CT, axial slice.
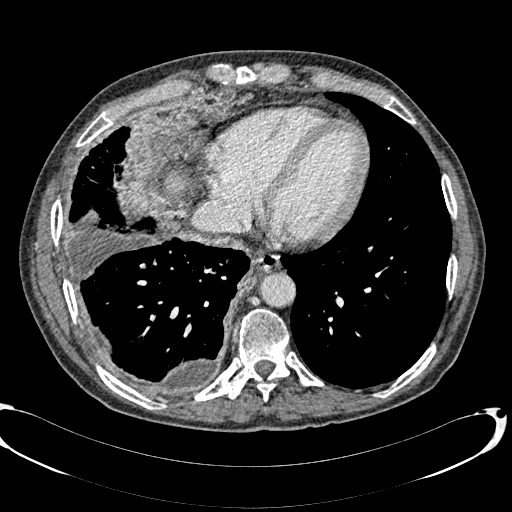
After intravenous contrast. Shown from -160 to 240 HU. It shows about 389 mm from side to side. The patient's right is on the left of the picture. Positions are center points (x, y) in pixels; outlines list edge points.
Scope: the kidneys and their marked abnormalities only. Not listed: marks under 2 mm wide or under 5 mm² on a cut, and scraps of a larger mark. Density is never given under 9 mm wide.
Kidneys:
No kidney is on this slice, which lies about 8 cm above the level of the kidney.